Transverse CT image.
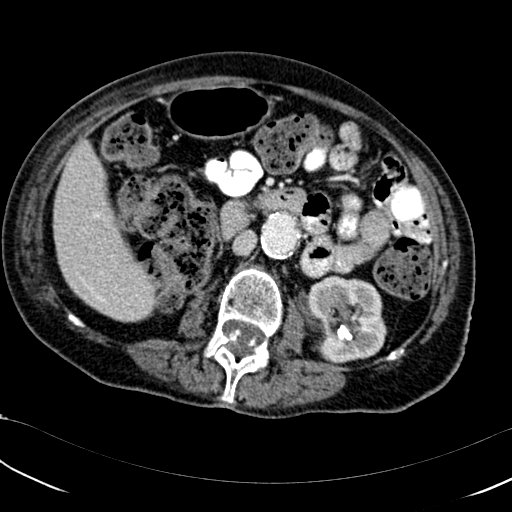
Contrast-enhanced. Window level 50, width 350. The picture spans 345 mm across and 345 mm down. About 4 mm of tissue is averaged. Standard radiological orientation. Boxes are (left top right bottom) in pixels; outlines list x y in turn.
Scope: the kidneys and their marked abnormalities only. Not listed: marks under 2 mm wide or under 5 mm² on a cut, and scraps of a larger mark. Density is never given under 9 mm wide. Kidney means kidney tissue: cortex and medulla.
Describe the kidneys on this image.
There is no right kidney. Left kidney tissue: (307 274 388 364), at the level of its lower pole.
Left renal focal abnormality, at (340 293 349 305); only its edge is cut here.